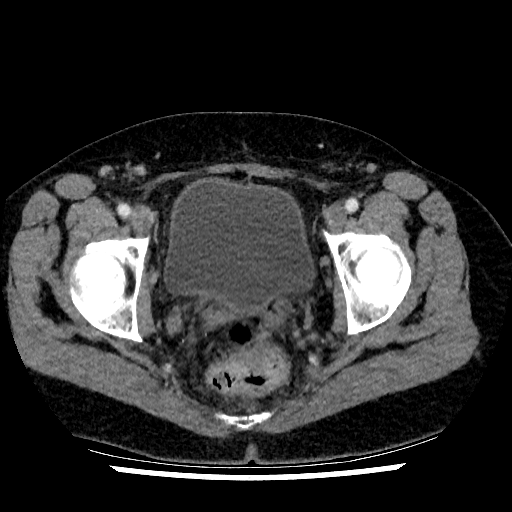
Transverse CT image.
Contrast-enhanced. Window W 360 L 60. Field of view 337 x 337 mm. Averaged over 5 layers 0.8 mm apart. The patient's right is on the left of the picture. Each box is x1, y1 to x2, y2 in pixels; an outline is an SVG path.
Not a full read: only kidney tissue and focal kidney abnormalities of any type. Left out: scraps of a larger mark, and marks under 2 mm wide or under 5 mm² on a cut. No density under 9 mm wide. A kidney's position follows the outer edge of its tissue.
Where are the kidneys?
This slice is roughly 16 cm below the level of the kidneys and shows no kidney.
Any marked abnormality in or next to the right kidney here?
No.
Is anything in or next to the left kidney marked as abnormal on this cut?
No.